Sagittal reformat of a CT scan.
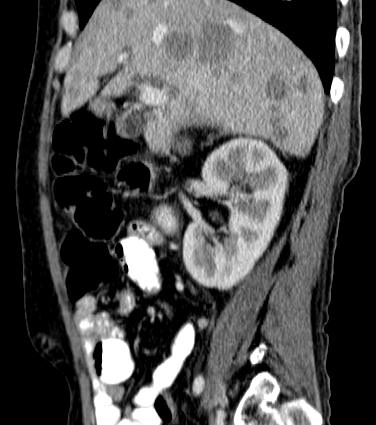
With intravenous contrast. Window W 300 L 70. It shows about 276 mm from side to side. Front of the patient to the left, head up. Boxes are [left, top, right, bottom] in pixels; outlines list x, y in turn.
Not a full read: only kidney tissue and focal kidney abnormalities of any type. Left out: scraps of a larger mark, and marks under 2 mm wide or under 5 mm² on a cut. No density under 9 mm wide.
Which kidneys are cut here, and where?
Right kidney [181, 136, 290, 291].
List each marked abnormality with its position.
No focal abnormality is marked in the right kidney on this image.